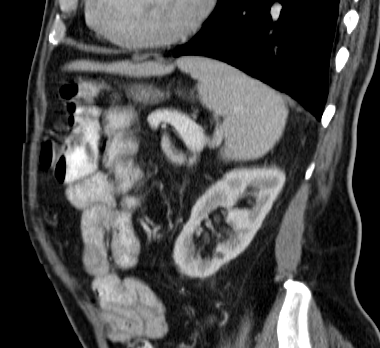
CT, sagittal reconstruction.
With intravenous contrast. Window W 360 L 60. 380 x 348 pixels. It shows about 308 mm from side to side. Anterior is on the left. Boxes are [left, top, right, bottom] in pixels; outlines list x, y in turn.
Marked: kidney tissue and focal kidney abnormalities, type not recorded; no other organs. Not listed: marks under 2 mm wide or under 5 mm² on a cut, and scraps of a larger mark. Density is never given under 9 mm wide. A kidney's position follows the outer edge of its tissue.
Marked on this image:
Left kidney tissue: outline [262, 167, 278, 167, 284, 172, 285, 182, 278, 198, 275, 200, 272, 206, 272, 209, 269, 211, 269, 213, 263, 221, 263, 224, 247, 248, 235, 259, 219, 269, 215, 275, 211, 276, 208, 279, 191, 279, 187, 276, 182, 275, 174, 262, 174, 246, 180, 232, 190, 217, 195, 202, 207, 189, 233, 169].
- 6 by 4 mm abnormality of the left kidney, lower third, at [216, 251, 224, 260].